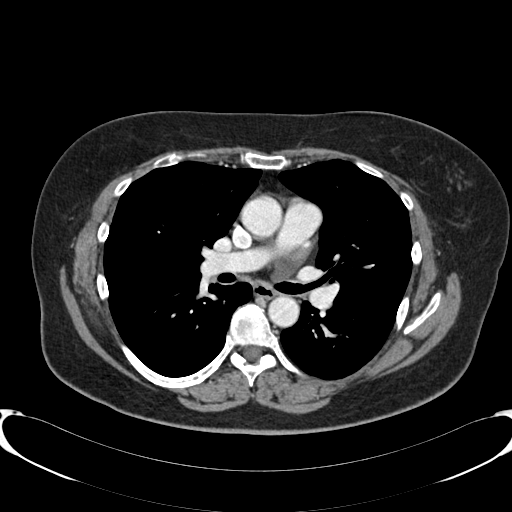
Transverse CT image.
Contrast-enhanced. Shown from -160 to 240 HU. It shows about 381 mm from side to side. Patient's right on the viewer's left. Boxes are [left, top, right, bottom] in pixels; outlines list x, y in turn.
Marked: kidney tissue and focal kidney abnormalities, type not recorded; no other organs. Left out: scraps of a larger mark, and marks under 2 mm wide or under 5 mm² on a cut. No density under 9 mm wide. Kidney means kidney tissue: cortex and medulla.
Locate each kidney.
This slice is about 15 cm above the level of the kidneys and shows no kidney.
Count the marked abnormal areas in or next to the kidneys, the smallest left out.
None.